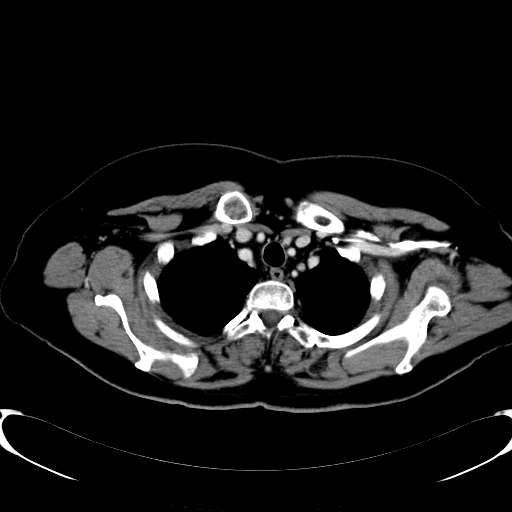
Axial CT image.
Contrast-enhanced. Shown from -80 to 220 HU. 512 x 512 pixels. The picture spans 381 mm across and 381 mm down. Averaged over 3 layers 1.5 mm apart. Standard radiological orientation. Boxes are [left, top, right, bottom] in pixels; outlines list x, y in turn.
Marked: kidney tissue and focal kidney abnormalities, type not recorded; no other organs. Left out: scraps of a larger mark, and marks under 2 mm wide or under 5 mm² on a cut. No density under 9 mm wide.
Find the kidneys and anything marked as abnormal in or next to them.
The slice lies above the level of the kidneys, by roughly 26 cm; no kidney tissue is cut.